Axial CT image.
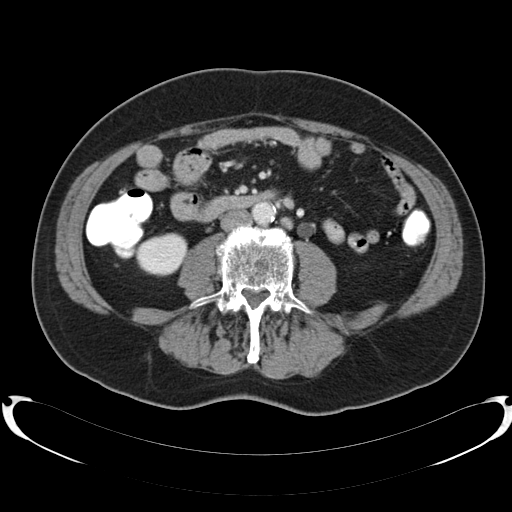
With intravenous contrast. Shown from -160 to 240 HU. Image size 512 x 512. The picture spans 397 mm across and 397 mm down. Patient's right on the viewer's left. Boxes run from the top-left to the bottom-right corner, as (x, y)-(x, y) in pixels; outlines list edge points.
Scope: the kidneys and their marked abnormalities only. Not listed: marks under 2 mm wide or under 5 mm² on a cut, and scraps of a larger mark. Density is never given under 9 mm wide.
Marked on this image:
Right kidney tissue: (136, 231)-(188, 276), at the level of its lower pole. This cut lies at the very end of the left kidney.
The right kidney shows no marked focal lesion here.